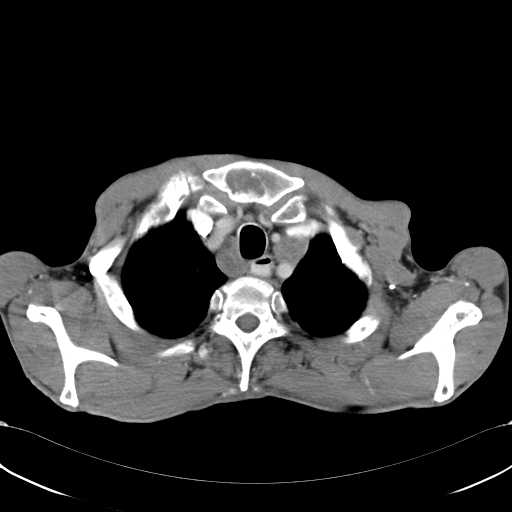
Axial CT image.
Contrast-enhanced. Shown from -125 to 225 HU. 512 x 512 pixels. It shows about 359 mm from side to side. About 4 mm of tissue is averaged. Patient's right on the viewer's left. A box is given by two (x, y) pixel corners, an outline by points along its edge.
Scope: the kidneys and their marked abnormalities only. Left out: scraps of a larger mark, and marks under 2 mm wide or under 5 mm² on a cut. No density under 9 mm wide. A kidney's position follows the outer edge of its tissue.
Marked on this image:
The slice lies above the level of the kidney, by roughly 28 cm; no kidney tissue is cut.